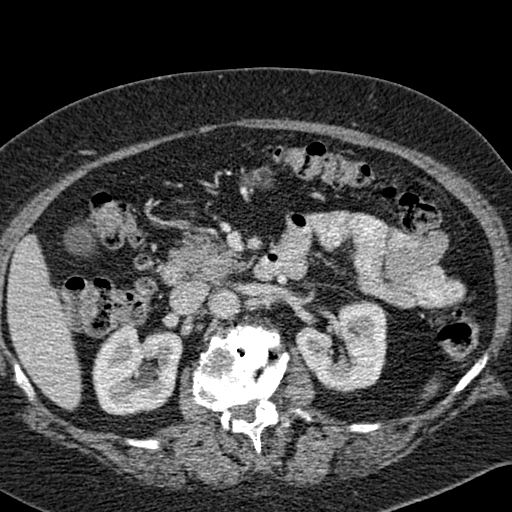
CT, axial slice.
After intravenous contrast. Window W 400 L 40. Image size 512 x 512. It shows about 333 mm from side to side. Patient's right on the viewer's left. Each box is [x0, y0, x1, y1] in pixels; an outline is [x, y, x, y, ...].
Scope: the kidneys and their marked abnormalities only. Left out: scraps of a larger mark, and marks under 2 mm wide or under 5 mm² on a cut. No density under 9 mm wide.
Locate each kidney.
The right renal parenchyma is at [92, 324, 183, 417]. Left kidney [295, 301, 388, 393].
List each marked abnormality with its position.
No abnormality is recorded in either kidney on this cut.